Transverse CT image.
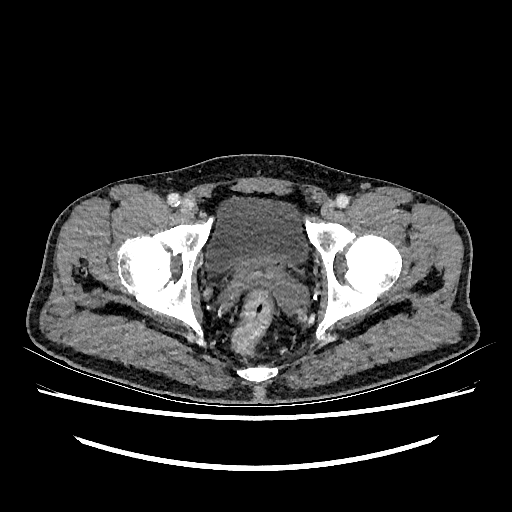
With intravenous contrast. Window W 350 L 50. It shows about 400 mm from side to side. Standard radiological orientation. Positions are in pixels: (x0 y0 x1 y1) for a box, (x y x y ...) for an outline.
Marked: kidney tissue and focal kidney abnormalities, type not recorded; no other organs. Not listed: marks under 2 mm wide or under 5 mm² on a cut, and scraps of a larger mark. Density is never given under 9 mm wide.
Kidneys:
This slice is about 16 cm below the level of the kidneys and shows no kidney.